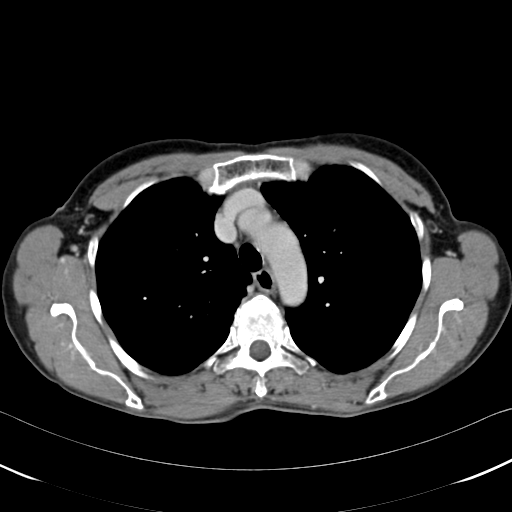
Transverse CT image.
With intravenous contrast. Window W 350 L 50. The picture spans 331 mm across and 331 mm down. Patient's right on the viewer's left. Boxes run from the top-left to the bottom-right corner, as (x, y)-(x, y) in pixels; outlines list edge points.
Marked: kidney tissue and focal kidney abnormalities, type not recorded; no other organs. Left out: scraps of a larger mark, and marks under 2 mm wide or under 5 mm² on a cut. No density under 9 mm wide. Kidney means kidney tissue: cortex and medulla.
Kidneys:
This slice is roughly 18 cm above the level of the kidneys and shows no kidney.